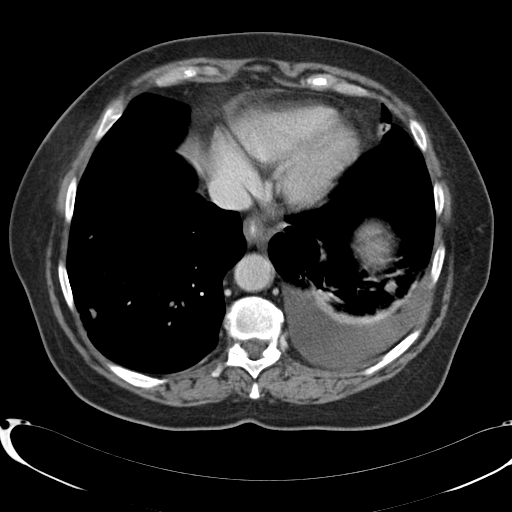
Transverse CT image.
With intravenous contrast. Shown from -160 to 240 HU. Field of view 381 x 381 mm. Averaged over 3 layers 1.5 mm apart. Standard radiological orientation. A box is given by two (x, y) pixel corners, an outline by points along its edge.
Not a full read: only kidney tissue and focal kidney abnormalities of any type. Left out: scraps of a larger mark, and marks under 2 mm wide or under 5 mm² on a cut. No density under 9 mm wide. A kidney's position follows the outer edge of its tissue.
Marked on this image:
This slice is roughly 5 cm above the level of the kidneys and shows no kidney.